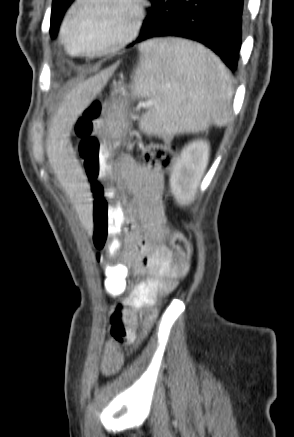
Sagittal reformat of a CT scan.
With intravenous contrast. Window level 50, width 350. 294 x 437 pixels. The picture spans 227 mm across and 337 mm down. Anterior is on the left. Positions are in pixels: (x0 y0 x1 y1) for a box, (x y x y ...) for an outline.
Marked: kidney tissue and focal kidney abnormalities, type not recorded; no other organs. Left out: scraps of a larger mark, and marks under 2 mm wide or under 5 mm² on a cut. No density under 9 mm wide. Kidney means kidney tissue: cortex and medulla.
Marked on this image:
The left renal parenchyma is at (169 137 211 207).
The left kidney shows no marked lesion here.